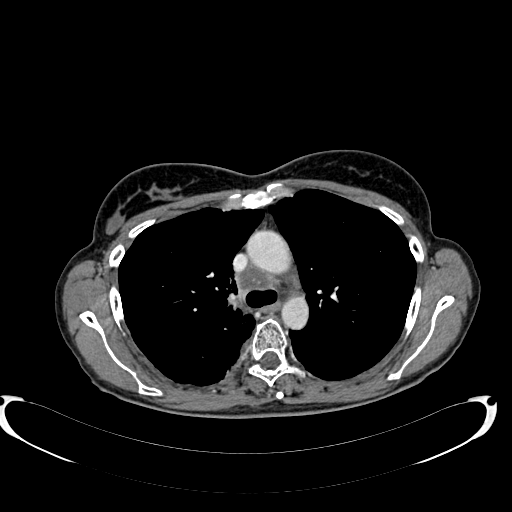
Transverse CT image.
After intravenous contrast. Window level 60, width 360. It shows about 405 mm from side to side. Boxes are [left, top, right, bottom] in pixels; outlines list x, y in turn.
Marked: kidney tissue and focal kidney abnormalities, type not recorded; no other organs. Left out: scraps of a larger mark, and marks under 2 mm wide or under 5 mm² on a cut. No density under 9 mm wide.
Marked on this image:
No kidney is on this slice, which lies roughly 18 cm above the level of the kidney.